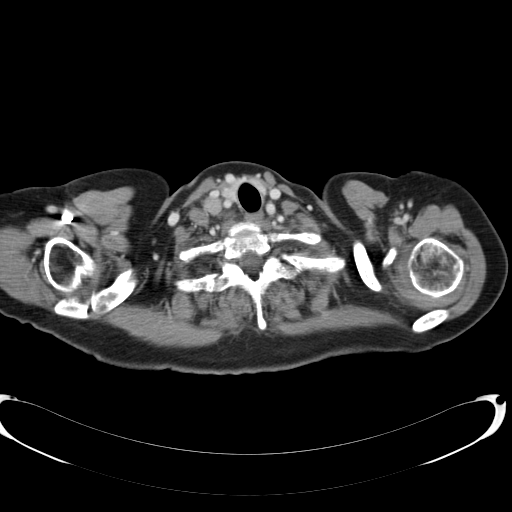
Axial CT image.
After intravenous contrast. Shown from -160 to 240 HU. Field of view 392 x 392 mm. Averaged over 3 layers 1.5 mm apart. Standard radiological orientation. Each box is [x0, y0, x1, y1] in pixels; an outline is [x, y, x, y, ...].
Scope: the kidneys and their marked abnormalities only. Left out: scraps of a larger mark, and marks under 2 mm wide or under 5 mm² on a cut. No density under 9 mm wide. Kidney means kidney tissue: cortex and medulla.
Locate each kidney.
The slice lies above the level of the kidneys, by roughly 26 cm; no kidney tissue is cut.
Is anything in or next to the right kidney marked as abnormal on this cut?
No.
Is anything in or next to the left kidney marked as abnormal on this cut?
No.